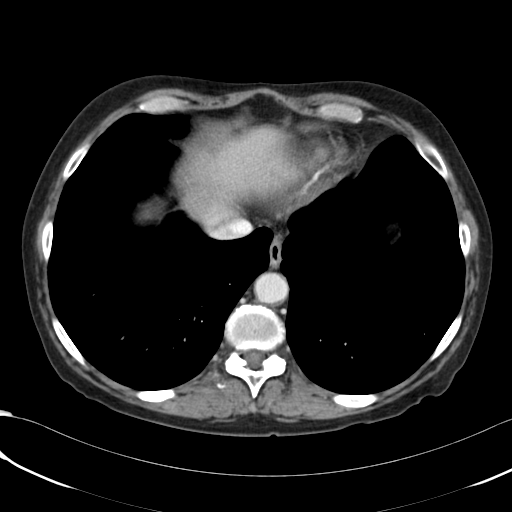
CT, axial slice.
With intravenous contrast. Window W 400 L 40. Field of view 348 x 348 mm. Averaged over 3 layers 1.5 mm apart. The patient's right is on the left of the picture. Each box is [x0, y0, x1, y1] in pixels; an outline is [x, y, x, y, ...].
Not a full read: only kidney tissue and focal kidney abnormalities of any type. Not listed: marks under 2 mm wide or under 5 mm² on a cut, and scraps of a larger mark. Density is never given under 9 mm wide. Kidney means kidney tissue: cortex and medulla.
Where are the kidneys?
This slice is roughly 5 cm above the level of the kidneys and shows no kidney.
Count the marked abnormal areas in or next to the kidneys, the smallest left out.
None.